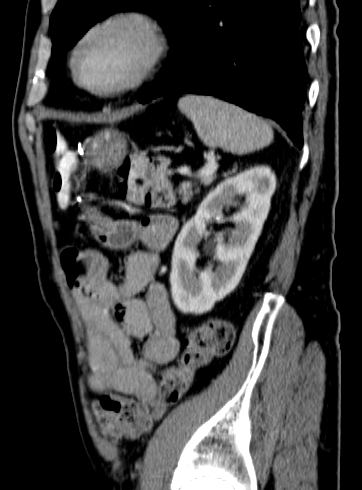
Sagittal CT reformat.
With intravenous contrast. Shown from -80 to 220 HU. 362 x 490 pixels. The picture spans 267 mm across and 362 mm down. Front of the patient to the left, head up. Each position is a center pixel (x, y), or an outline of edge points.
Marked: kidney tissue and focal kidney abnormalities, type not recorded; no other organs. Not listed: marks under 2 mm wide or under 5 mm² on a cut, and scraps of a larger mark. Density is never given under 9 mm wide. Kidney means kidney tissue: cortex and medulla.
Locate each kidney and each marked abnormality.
Left kidney tissue: outline (256, 165) (267, 165) (271, 168) (276, 177) (276, 188) (271, 198) (271, 204) (268, 215) (265, 220) (260, 236) (257, 240) (256, 246) (251, 255) (251, 258) (249, 259) (248, 264) (245, 268) (244, 274) (237, 287) (224, 299) (216, 303) (211, 310) (200, 315) (184, 314) (177, 308) (173, 302) (170, 284) (172, 255) (177, 236) (184, 224) (191, 217) (194, 216) (199, 205) (212, 189) (221, 181) (228, 177) (232, 177) (243, 170).
No abnormality is recorded in the left kidney on this cut.